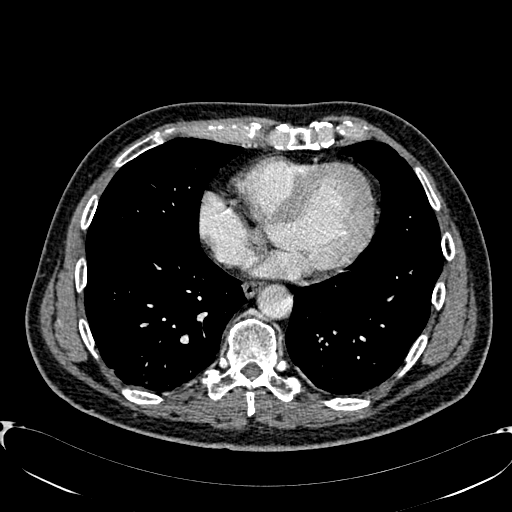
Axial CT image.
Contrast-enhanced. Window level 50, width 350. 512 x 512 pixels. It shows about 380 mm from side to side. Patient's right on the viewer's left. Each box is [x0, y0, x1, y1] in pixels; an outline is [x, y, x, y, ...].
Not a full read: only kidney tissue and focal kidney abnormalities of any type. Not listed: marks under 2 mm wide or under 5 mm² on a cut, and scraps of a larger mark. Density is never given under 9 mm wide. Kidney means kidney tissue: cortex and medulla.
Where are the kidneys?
The slice lies above the level of the kidney, by about 8 cm; no kidney tissue is cut.
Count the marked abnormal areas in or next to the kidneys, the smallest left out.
None.